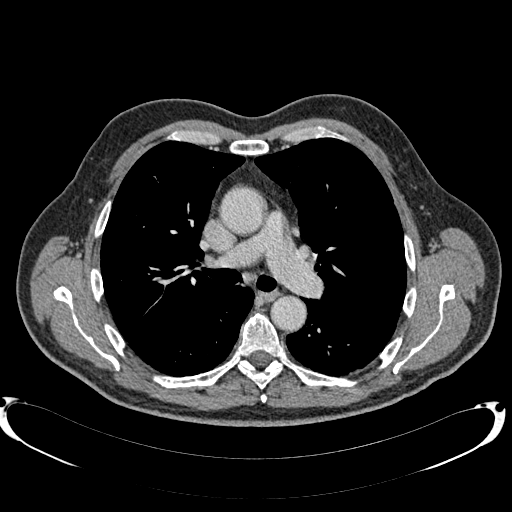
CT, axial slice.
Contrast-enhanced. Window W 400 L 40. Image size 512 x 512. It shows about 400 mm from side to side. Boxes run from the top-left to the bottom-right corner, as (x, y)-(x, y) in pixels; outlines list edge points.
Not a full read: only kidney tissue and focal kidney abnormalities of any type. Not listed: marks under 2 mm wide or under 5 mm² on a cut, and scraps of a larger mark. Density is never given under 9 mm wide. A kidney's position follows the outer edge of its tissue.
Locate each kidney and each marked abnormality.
This slice is about 14 cm above the level of the kidneys and shows no kidney.